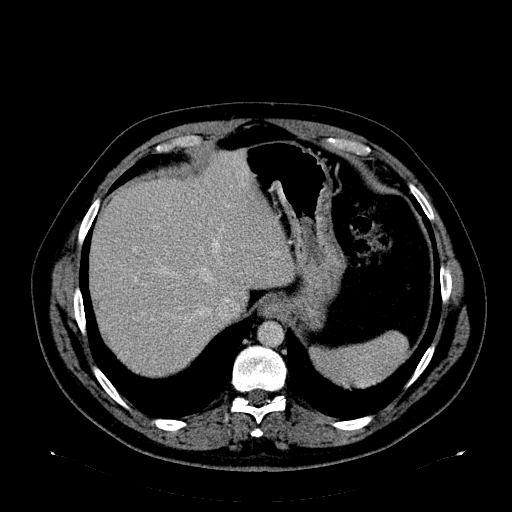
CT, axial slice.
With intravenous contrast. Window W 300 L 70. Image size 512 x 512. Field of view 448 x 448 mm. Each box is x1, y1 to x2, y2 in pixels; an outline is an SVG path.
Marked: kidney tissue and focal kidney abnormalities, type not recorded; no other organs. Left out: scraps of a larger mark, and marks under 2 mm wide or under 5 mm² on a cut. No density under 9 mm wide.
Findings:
No kidney is on this slice, which lies roughly 5 cm above the level of the kidneys.